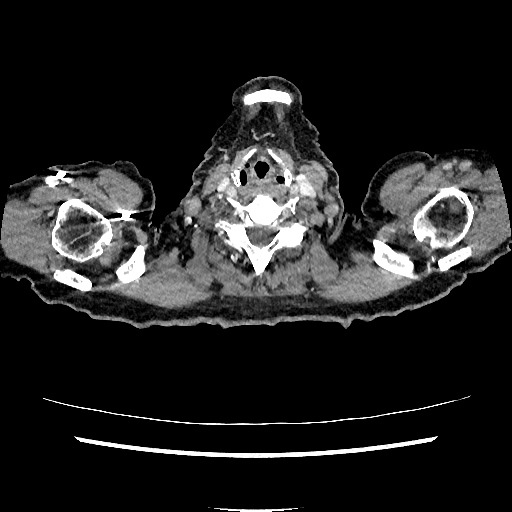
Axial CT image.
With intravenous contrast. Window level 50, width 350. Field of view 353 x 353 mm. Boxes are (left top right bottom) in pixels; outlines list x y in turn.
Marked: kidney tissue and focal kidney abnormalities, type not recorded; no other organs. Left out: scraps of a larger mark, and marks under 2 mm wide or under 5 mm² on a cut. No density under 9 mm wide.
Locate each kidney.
No kidney is on this slice, which lies roughly 27 cm above the level of the kidneys.
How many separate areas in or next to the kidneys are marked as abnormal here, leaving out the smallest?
None.